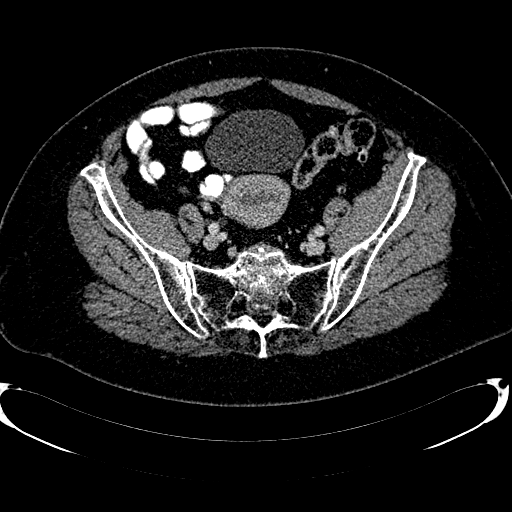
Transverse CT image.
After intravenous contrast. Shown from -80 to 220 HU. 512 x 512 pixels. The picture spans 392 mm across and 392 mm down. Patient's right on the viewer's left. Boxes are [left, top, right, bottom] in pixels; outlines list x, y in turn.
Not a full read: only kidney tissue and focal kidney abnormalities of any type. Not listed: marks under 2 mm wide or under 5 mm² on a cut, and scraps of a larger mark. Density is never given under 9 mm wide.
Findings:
No kidney is on this slice, which lies about 8 cm below the level of the kidneys.